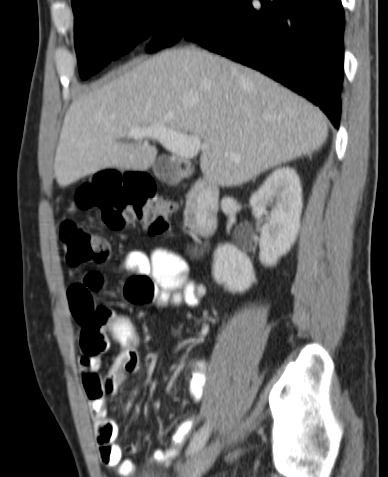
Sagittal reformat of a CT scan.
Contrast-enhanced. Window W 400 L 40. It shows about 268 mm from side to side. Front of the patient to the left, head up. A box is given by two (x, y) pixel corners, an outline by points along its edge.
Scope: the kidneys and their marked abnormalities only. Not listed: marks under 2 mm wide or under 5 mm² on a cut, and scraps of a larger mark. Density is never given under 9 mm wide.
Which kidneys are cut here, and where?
Right kidney tissue: in two parts, outline (221, 245) (230, 245) (237, 247) (242, 253) (248, 256) (251, 261) (253, 270) (252, 278) (250, 281) (250, 285) (243, 291) (229, 290) (222, 284) (218, 283) (213, 277) (214, 257) (217, 248) and outline (281, 167) (288, 167) (290, 169) (293, 169) (298, 176) (301, 188) (302, 210) (297, 227) (297, 236) (290, 249) (282, 255) (272, 266) (266, 266) (260, 259) (260, 235) (264, 227) (269, 222) (268, 215) (272, 209) (269, 207) (265, 210) (266, 212) (261, 217) (255, 217) (252, 212) (253, 207) (251, 198) (262, 187) (268, 177) (274, 171).
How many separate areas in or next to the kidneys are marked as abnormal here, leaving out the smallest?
None.
The right kidney shows no marked focal abnormality here.